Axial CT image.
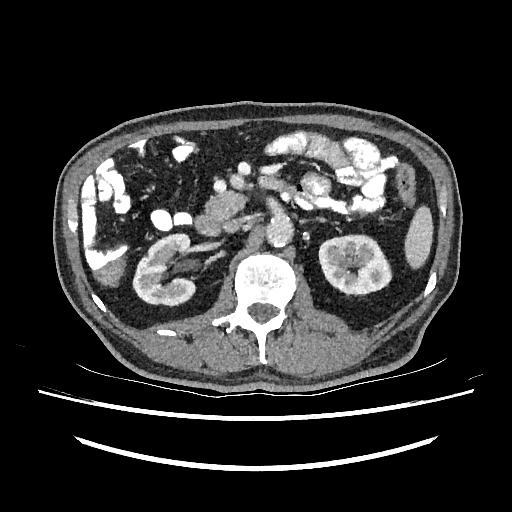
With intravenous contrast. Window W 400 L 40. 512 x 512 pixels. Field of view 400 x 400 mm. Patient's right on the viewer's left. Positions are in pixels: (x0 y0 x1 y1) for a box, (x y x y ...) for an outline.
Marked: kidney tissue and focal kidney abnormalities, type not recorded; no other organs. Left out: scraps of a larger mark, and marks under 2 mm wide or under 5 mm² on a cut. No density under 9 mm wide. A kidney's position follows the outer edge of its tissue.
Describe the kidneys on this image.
Right kidney tissue: outline (177 233 183 233 189 236 191 239 191 245 186 252 176 254 172 256 174 257 172 261 169 261 166 264 166 270 159 280 159 282 161 285 167 285 174 278 188 278 192 280 195 284 196 293 191 298 178 305 162 306 146 304 147 303 138 296 134 289 135 271 141 258 146 254 147 250 150 247 164 238), at the level of its interpolar region. Left kidney tissue: outline (341 236 366 236 379 244 388 259 392 269 392 279 386 288 362 296 347 296 344 293 341 293 340 291 334 290 330 286 325 280 323 270 319 263 319 245 326 240), at the level of its upper pole.
No focal abnormality is marked in either kidney on this image.